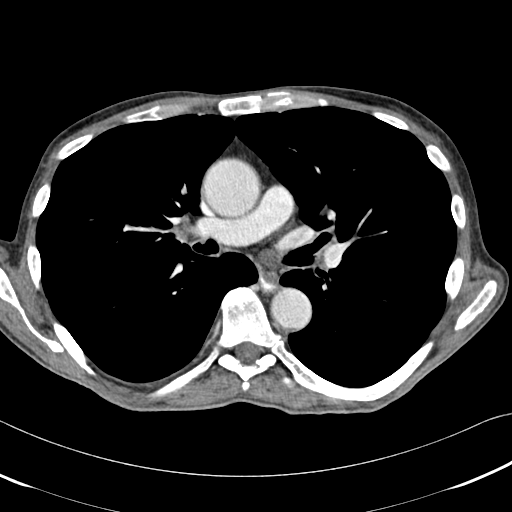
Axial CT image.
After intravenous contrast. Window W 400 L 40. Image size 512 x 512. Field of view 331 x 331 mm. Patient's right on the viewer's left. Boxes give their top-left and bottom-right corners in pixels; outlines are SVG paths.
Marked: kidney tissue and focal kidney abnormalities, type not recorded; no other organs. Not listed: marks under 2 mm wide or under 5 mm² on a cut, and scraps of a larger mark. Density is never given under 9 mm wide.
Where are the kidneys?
This slice is roughly 12 cm above the level of the kidneys and shows no kidney.
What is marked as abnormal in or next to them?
None.